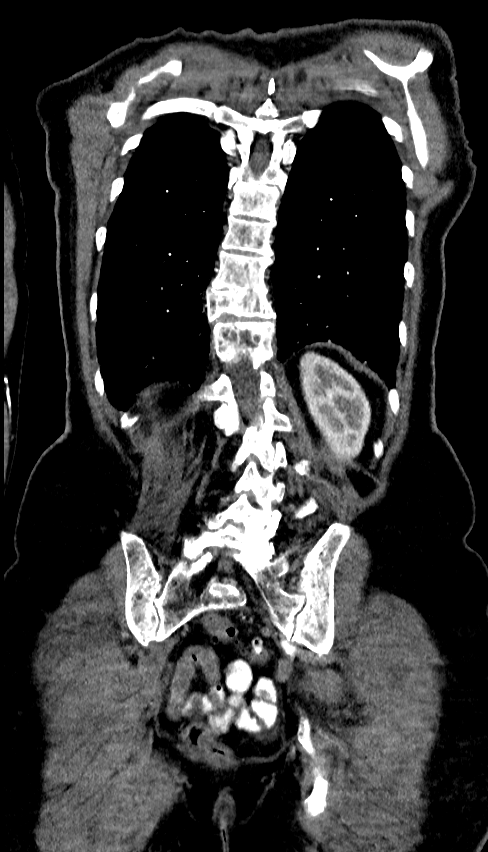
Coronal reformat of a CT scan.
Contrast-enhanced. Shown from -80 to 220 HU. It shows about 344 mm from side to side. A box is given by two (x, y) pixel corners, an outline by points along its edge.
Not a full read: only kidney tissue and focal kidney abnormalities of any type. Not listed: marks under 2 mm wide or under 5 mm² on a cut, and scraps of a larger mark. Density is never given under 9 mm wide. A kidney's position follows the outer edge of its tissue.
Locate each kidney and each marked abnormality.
The right kidney is not seen on this cut. The left renal parenchyma is at (300, 350)-(372, 464).
No focal lesion is recorded in the left kidney on this cut.